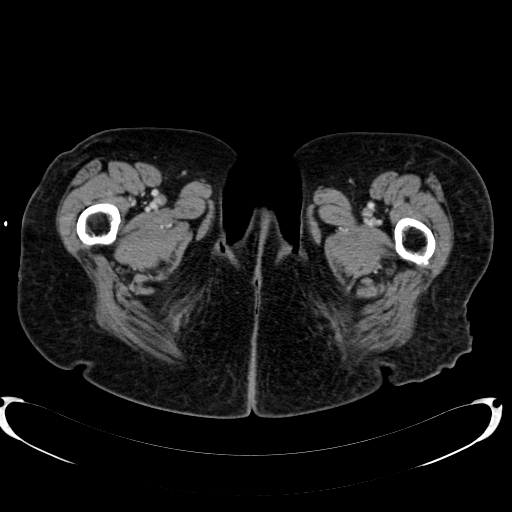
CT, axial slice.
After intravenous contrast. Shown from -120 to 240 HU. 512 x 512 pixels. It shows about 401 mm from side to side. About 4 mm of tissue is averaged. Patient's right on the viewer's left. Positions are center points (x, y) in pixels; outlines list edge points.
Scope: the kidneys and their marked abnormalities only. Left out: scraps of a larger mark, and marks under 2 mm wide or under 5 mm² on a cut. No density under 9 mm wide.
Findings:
The slice lies below the level of the kidneys, by about 22 cm; no kidney tissue is cut.